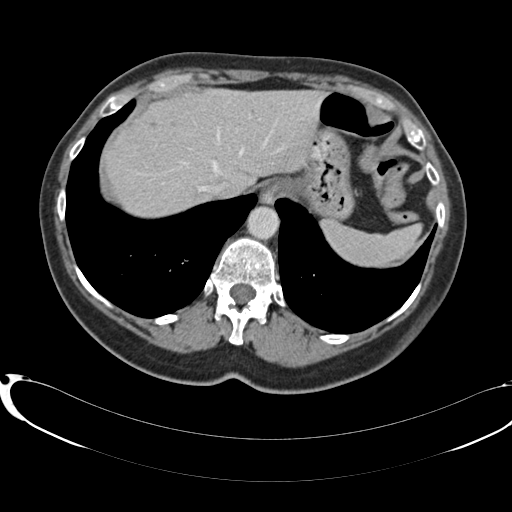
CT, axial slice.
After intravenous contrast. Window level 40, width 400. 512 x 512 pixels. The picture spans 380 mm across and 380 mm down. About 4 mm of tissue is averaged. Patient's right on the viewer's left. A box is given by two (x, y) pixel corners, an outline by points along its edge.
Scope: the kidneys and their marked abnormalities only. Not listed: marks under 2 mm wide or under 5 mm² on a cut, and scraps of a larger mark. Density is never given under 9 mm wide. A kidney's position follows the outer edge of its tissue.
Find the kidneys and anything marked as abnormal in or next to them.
No kidney is on this slice, which lies about 5 cm above the level of the kidneys.